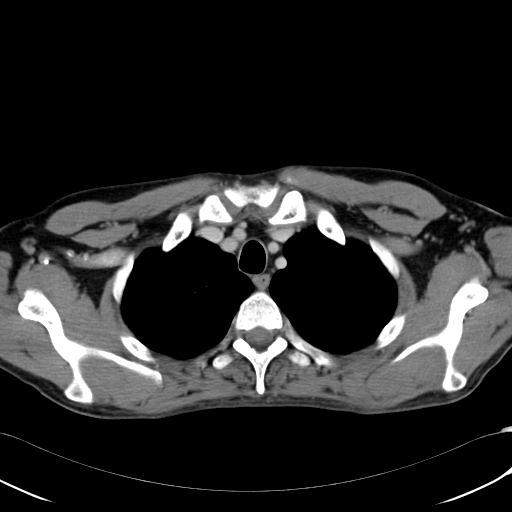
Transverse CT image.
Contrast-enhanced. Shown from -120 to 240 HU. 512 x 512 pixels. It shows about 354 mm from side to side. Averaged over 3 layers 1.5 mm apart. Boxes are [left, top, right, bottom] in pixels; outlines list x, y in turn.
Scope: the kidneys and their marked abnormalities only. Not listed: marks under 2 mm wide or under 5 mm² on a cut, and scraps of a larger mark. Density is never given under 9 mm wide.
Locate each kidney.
The slice lies above the level of the kidneys, by about 27 cm; no kidney tissue is cut.
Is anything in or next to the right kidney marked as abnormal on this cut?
No.
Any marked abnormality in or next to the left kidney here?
No.